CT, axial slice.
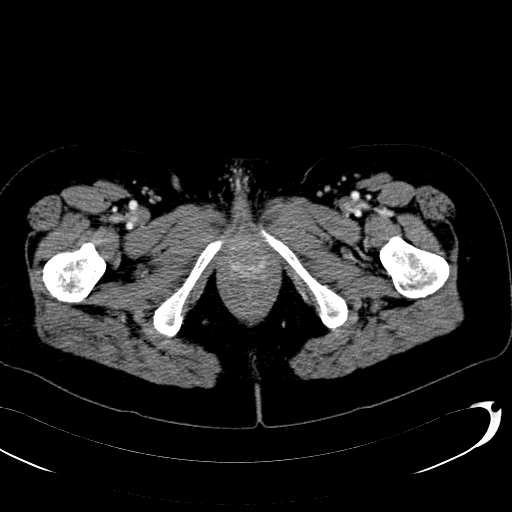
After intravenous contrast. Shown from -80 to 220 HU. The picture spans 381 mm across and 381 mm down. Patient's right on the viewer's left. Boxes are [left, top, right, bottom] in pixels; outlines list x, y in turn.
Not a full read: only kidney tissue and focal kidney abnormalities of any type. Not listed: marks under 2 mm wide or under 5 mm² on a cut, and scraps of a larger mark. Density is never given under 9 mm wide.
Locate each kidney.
No kidney is on this slice, which lies roughly 19 cm below the level of the kidneys.
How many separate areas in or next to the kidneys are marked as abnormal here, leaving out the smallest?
None.